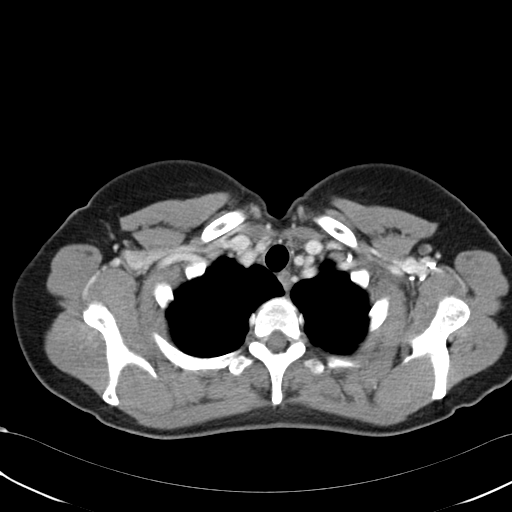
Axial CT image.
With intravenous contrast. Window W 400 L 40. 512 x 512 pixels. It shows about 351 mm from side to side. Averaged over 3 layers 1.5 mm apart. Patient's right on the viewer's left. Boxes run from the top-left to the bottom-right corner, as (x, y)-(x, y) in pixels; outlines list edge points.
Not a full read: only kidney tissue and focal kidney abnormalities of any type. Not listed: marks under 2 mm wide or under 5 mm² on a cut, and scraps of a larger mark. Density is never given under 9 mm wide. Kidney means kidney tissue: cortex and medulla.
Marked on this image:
This slice is about 21 cm above the level of the kidneys and shows no kidney.